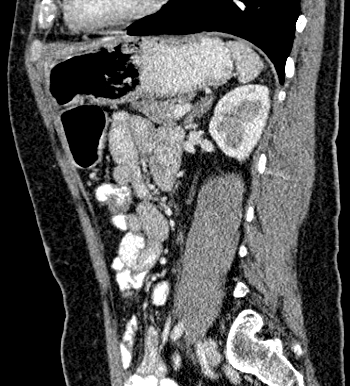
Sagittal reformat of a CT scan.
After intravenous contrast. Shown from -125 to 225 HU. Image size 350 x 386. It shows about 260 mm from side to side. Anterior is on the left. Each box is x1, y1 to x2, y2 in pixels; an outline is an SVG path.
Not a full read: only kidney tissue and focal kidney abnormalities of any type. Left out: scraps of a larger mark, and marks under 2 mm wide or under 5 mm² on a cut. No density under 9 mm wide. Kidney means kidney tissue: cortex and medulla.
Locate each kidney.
Left kidney x1=207 y1=83 x2=271 y2=160.
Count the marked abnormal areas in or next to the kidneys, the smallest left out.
None.
No focal abnormality is marked in the left kidney on this image.